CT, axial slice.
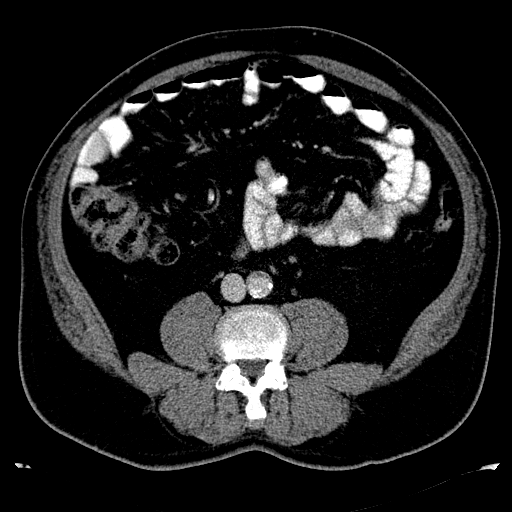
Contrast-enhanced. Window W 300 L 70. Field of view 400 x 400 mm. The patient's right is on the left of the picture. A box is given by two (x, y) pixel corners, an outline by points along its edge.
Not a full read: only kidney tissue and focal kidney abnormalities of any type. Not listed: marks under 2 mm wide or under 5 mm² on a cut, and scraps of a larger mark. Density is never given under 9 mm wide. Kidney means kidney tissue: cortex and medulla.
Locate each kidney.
The slice lies below the level of the kidneys, by less than 3 cm; no kidney tissue is cut.
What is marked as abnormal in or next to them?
None.